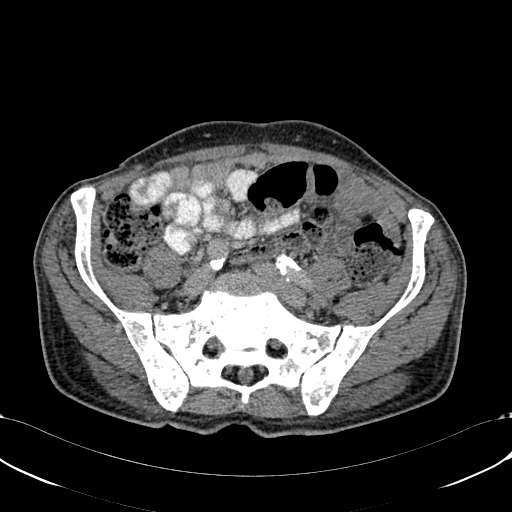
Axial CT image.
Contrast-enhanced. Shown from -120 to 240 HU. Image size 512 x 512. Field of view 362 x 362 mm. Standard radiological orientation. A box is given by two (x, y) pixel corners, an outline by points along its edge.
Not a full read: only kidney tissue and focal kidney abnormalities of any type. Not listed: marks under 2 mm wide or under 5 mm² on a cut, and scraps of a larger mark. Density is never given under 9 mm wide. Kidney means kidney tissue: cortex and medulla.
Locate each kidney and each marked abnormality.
This slice is about 6 cm below the level of the kidneys and shows no kidney.